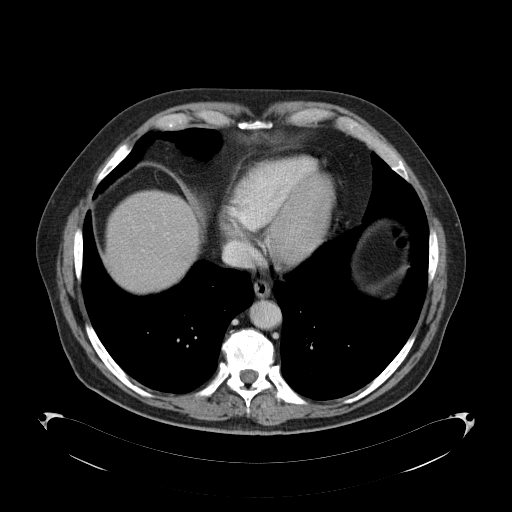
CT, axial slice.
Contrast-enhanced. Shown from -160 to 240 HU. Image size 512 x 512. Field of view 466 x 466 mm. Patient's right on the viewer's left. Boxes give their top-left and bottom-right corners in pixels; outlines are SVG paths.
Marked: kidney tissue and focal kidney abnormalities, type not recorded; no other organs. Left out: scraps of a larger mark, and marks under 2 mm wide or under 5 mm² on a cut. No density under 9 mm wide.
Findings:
This slice is about 10 cm above the level of the kidneys and shows no kidney.